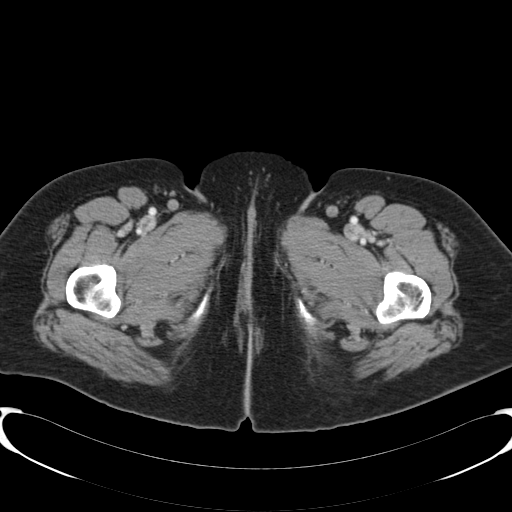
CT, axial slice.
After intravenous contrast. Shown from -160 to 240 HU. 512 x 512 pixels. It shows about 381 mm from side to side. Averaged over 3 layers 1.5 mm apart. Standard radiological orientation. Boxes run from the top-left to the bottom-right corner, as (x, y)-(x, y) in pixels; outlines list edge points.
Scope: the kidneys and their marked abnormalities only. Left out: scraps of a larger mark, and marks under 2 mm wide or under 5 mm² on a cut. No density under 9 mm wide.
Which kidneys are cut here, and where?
This slice is about 22 cm below the level of the kidneys and shows no kidney.
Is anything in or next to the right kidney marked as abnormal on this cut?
No.
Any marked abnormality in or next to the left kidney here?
No.